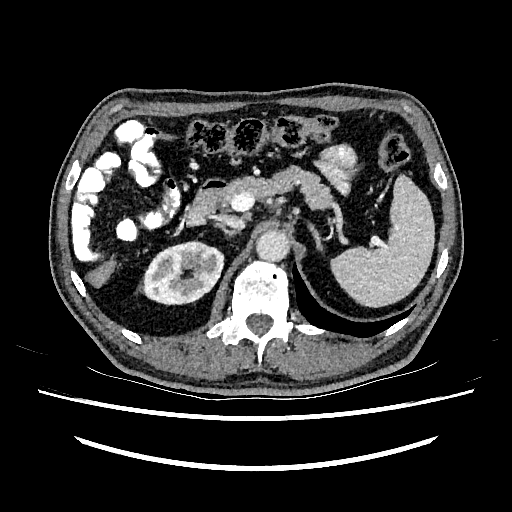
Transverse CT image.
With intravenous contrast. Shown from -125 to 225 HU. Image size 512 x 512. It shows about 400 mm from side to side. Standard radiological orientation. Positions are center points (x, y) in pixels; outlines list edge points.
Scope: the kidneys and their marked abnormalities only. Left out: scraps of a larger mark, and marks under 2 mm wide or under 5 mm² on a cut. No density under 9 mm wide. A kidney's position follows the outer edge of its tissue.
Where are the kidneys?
Right kidney tissue: outline (190, 241) (203, 242) (208, 245) (215, 246) (222, 252) (225, 261) (219, 282) (210, 292) (202, 298) (190, 303) (169, 305) (150, 300) (144, 294) (143, 281) (145, 274) (154, 258) (166, 249), at the level of its upper pole. No left kidney on this image.
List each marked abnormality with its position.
No focal abnormality is marked in the right kidney on this image.